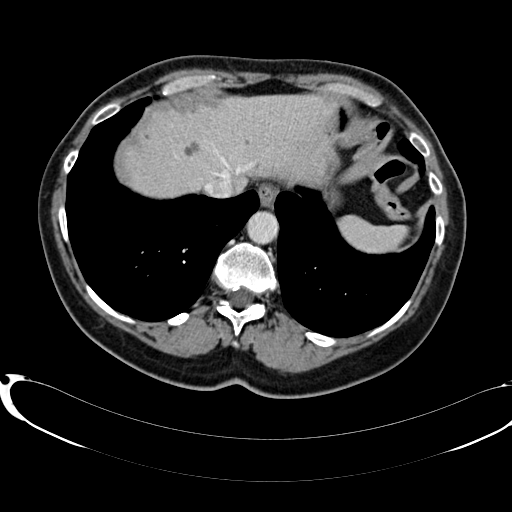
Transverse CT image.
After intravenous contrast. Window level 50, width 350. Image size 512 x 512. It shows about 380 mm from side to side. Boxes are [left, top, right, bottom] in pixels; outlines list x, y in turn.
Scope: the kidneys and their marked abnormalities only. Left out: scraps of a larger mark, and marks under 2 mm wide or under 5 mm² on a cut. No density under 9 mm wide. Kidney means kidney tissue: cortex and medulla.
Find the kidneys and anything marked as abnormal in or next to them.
The slice lies above the level of the kidneys, by roughly 6 cm; no kidney tissue is cut.